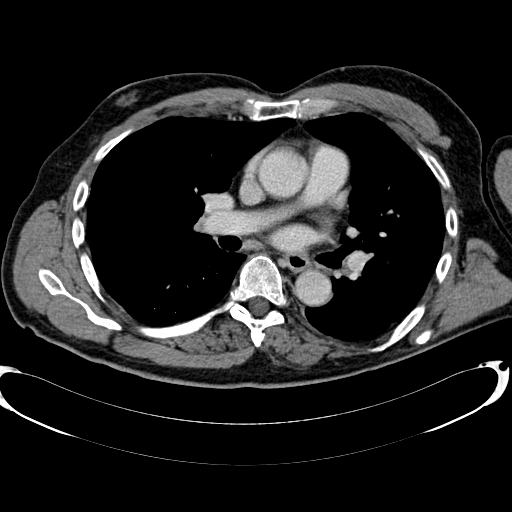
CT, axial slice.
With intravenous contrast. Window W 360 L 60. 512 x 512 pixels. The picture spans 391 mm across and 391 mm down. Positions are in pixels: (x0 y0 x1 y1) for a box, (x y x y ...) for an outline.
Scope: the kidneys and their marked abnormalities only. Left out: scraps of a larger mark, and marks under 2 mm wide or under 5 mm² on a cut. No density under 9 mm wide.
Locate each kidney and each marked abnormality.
This slice is about 15 cm above the level of the kidneys and shows no kidney.